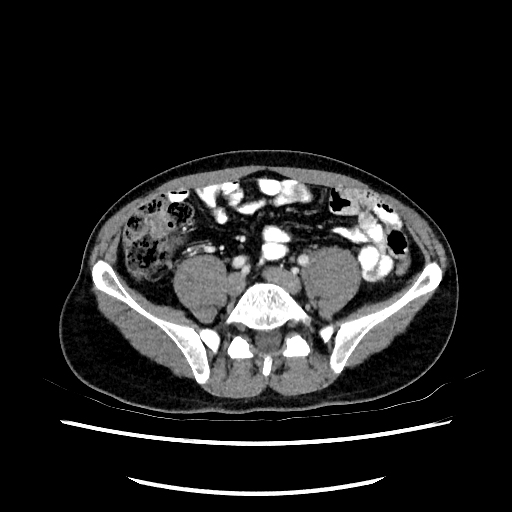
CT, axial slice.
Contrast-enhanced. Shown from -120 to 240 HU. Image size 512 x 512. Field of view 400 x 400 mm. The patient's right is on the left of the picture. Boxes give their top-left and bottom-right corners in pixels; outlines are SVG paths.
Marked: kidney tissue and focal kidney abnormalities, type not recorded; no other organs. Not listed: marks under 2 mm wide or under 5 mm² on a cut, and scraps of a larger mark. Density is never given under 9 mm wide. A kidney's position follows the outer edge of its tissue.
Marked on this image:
The slice lies below the level of the kidneys, by roughly 6 cm; no kidney tissue is cut.